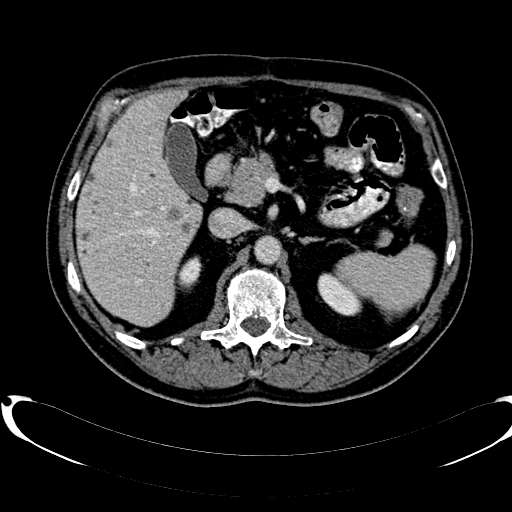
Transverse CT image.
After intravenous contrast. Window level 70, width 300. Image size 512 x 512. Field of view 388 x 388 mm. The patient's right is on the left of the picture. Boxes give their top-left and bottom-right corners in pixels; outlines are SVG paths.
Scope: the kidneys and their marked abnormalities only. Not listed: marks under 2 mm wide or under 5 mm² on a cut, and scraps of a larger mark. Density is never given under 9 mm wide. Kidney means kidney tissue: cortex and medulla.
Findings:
Right kidney tissue: x1=176 y1=255 x2=203 y2=290; the slice crosses its upper pole. The left renal parenchyma is at x1=316 y1=271 x2=364 y2=317, at the level of its upper pole.
No focal abnormality is marked in either kidney on this image.